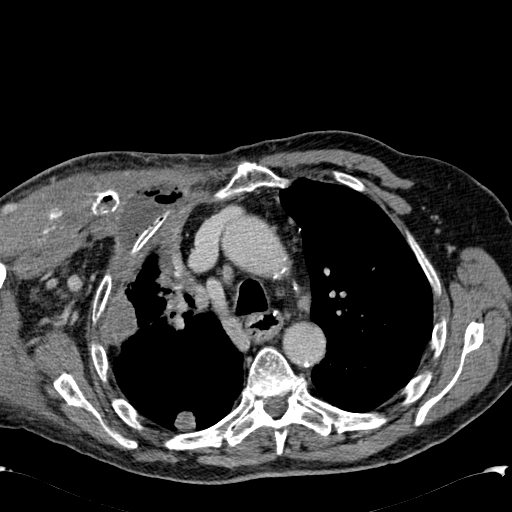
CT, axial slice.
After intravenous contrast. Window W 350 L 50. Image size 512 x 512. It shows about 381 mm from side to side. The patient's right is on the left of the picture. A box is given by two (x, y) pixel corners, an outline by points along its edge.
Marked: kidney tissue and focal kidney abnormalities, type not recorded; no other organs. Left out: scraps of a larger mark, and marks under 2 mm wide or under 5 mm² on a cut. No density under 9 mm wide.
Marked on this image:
This slice is roughly 18 cm above the level of the kidneys and shows no kidney.